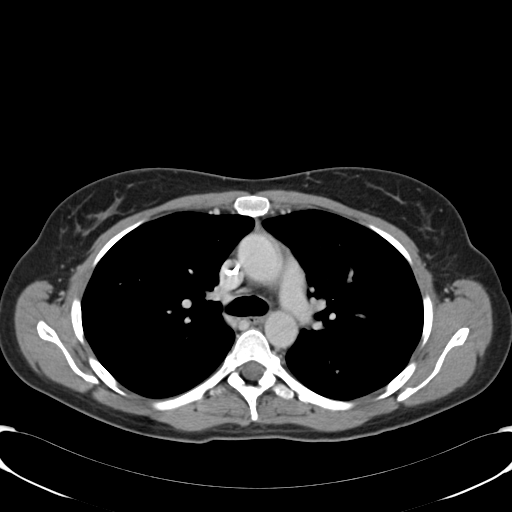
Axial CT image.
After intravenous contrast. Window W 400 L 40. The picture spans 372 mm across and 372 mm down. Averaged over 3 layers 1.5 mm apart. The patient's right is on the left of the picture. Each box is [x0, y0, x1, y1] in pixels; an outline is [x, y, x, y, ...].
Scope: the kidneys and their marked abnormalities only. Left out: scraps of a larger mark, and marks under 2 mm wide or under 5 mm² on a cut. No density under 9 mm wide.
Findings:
No kidney is on this slice, which lies about 13 cm above the level of the kidneys.